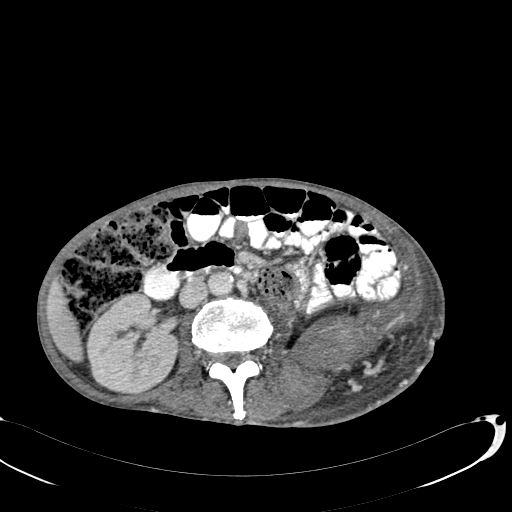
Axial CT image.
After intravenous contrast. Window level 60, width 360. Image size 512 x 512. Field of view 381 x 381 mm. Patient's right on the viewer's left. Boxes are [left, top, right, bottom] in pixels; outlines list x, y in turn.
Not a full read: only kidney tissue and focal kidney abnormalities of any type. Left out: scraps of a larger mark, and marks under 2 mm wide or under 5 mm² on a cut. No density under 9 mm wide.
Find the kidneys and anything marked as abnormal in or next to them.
The right renal parenchyma is at [86, 292, 179, 395]; the slice crosses its middle third. The left renal fossa holds no kidney.
No focal abnormality is marked in the right kidney on this image.